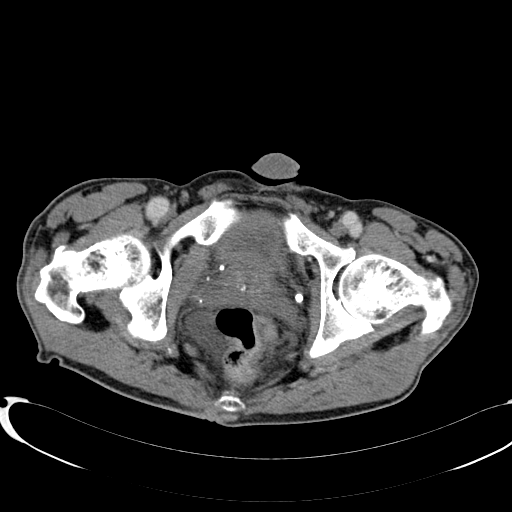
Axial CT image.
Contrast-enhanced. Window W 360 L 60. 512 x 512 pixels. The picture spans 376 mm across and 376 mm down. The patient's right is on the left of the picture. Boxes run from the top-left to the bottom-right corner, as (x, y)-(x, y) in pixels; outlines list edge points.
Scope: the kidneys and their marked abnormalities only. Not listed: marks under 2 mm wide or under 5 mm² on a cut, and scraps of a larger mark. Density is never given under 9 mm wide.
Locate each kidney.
This slice is about 20 cm below the level of the kidneys and shows no kidney.
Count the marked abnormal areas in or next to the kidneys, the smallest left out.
None.